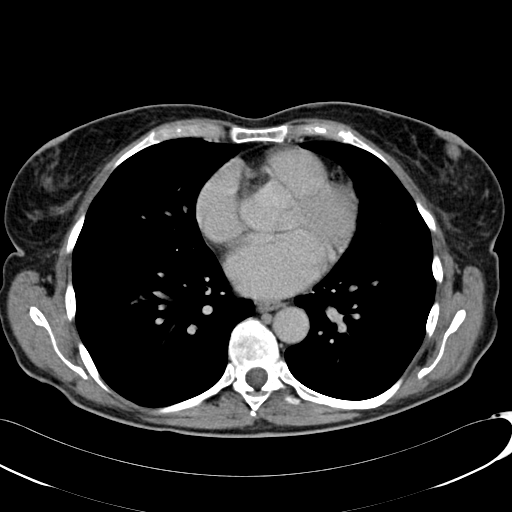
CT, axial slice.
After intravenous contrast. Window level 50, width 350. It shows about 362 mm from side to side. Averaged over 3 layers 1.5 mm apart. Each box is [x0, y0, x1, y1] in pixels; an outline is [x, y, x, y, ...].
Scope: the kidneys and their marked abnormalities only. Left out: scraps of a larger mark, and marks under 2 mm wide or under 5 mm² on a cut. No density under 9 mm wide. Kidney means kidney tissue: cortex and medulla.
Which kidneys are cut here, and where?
No kidney is on this slice, which lies about 8 cm above the level of the kidneys.
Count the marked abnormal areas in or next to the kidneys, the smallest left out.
None.